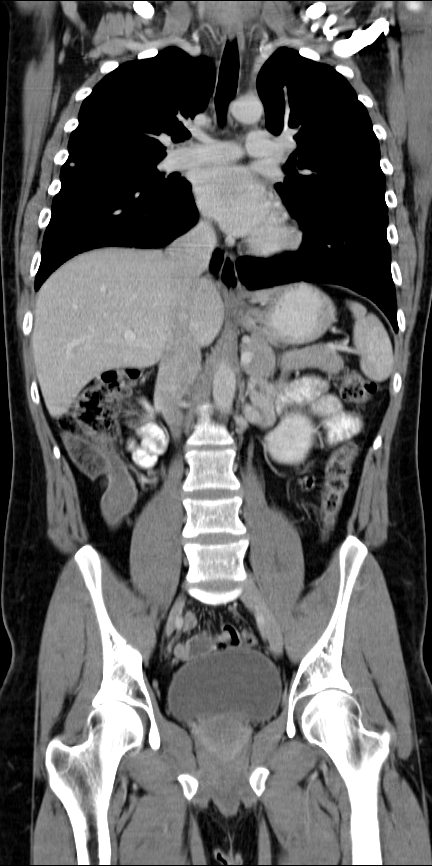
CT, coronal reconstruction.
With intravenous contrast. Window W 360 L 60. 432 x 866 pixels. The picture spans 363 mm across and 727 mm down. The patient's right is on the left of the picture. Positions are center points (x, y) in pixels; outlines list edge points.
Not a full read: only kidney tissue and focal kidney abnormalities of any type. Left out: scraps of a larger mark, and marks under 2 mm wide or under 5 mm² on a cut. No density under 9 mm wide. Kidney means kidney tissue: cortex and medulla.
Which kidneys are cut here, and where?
The right kidney is not seen on this cut. Left kidney tissue: outline (290, 413) (301, 413) (312, 422) (315, 429) (314, 441) (308, 454) (300, 464) (279, 464) (270, 456) (266, 450) (265, 440) (268, 434) (273, 431) (282, 420).
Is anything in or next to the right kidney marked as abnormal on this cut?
No.
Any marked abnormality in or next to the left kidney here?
No. No abnormality is recorded in the left kidney on this cut.